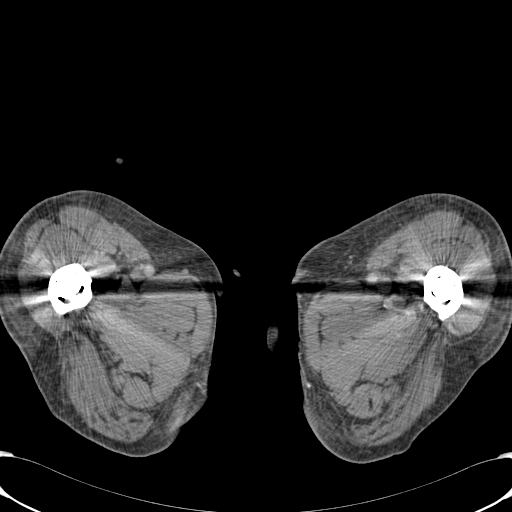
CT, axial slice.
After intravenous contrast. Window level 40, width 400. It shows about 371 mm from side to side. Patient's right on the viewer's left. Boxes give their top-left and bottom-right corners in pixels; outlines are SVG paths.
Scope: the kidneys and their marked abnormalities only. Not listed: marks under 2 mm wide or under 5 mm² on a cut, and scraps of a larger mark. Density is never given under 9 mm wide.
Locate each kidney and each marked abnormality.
This slice is roughly 25 cm below the level of the kidneys and shows no kidney.